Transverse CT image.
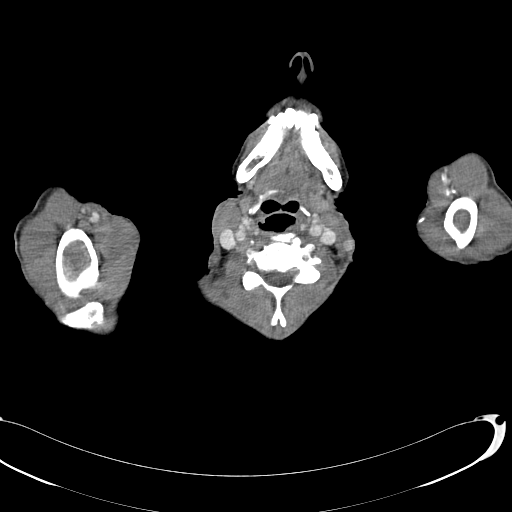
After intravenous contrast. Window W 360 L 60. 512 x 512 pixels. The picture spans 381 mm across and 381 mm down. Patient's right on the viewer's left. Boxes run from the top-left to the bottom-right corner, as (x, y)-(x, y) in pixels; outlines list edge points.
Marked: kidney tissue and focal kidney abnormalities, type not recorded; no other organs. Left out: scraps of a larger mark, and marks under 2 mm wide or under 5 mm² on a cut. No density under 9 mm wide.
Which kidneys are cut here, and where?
No kidney is on this slice, which lies about 37 cm above the level of the kidney.
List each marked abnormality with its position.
None.